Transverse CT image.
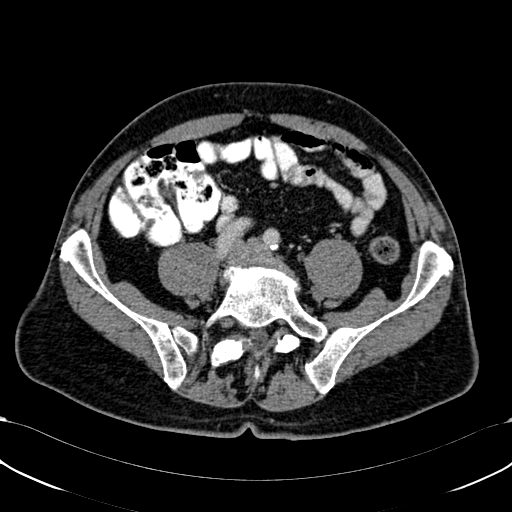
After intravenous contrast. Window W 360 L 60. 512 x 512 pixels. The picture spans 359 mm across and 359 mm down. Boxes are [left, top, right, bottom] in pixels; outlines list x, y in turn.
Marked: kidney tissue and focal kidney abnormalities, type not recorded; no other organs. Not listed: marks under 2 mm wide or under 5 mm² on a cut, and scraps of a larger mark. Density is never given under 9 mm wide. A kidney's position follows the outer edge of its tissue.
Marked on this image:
This slice is roughly 4 cm below the level of the kidneys and shows no kidney.